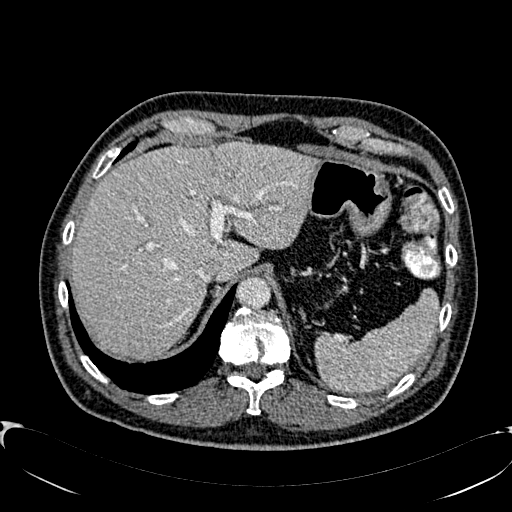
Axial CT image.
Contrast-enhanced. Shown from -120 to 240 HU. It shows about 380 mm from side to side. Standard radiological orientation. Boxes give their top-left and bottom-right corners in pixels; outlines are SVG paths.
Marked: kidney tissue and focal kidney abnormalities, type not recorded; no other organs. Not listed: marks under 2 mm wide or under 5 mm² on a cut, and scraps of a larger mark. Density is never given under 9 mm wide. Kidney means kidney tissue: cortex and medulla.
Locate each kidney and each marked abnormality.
This slice is less than 3 cm above the level of the kidney and shows no kidney.